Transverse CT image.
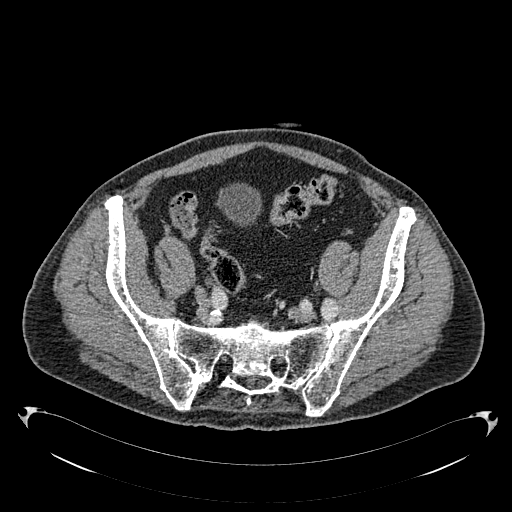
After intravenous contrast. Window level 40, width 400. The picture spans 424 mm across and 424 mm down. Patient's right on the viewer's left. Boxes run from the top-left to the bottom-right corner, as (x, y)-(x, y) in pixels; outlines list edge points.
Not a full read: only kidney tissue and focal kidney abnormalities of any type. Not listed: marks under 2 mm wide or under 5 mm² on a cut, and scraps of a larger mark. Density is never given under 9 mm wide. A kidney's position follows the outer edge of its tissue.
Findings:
No kidney is on this slice, which lies roughly 9 cm below the level of the kidney.